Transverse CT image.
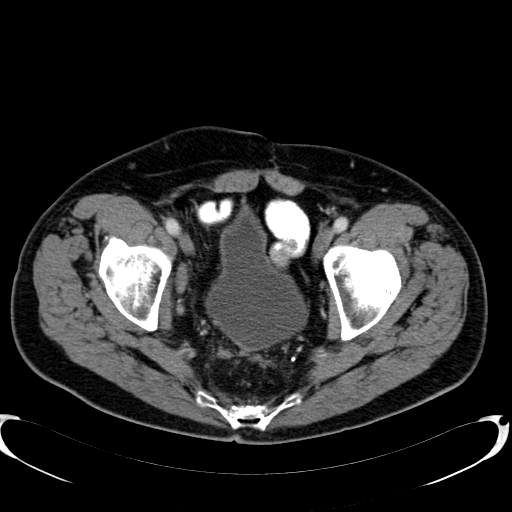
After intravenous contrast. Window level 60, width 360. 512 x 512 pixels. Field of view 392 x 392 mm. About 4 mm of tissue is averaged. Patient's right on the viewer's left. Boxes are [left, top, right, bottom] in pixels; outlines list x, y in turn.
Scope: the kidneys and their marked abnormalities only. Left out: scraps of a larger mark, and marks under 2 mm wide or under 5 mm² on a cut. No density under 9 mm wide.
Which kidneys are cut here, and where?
This slice is roughly 12 cm below the level of the kidneys and shows no kidney.
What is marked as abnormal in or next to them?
None.